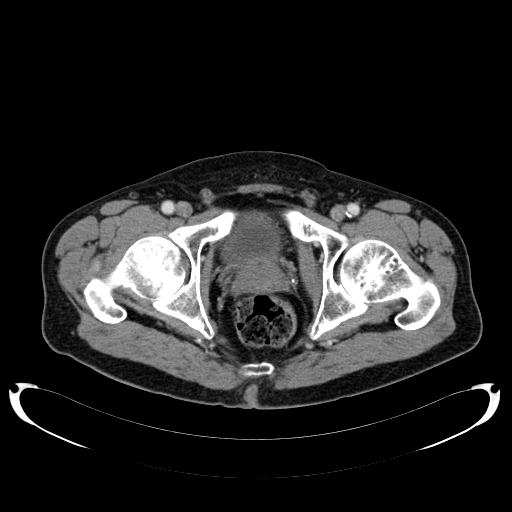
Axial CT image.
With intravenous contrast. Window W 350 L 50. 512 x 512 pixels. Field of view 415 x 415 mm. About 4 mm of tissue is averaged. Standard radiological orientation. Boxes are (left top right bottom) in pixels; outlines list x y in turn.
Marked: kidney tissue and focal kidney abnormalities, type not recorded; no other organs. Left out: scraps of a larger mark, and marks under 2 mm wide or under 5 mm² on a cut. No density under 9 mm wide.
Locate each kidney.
The slice lies below the level of the kidneys, by roughly 19 cm; no kidney tissue is cut.
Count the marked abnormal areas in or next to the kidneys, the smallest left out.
None.